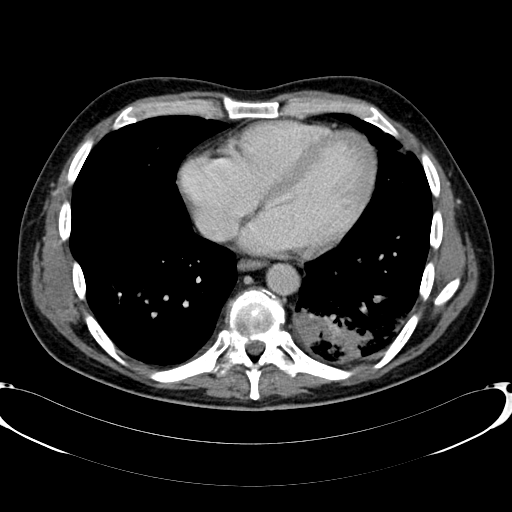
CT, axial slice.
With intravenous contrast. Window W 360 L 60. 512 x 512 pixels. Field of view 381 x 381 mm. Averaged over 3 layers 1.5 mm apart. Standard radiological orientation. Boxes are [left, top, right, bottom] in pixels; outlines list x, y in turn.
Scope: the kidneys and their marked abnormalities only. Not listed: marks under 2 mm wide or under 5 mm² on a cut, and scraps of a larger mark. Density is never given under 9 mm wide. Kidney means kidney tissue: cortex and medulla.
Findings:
No kidney is on this slice, which lies roughly 7 cm above the level of the kidneys.